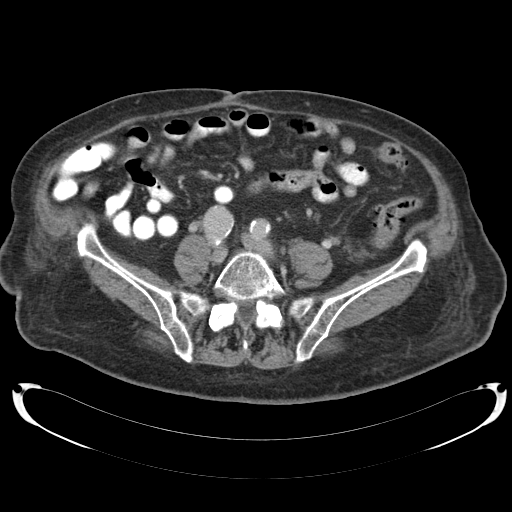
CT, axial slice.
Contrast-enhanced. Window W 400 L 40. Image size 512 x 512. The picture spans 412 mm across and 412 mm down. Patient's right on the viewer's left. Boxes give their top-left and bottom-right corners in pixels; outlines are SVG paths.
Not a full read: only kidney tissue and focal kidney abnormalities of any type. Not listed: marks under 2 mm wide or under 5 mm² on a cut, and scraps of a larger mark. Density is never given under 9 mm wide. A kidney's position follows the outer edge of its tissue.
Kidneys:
This slice is about 4 cm below the level of the kidneys and shows no kidney.